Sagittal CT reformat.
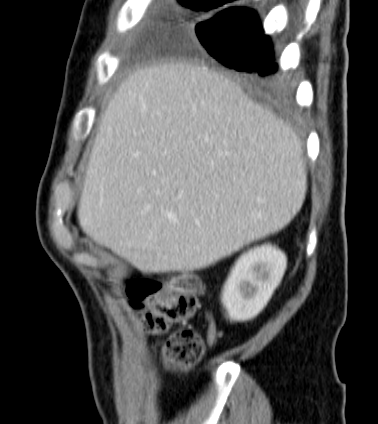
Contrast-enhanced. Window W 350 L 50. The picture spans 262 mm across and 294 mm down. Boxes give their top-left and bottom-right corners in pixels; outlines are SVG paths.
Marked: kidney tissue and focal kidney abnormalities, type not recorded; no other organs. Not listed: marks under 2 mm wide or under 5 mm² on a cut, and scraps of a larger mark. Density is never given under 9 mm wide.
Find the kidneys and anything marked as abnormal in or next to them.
Right kidney x1=219 y1=245 x2=288 y2=321.
No focal abnormality is marked in the right kidney on this image.